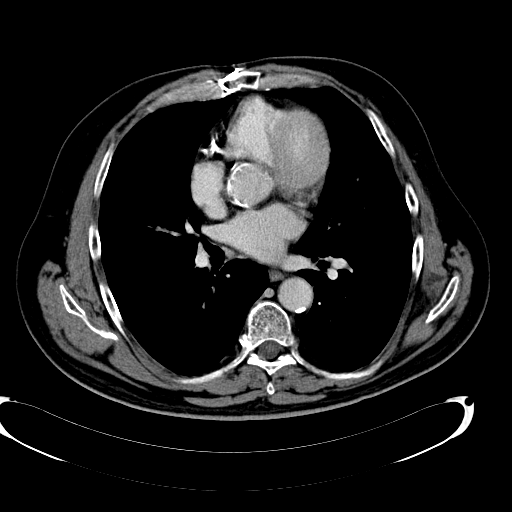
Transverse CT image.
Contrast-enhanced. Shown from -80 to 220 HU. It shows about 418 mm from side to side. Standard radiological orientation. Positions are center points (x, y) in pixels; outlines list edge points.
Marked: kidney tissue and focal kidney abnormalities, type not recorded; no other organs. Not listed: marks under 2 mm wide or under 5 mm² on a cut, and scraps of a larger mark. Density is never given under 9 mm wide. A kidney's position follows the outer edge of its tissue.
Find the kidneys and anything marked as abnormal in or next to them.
The slice lies above the level of the kidneys, by roughly 14 cm; no kidney tissue is cut.